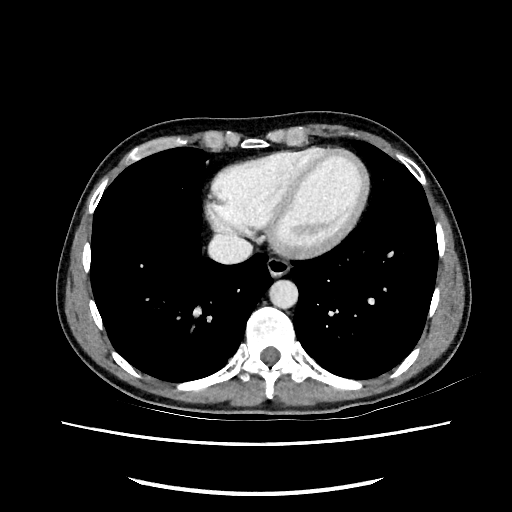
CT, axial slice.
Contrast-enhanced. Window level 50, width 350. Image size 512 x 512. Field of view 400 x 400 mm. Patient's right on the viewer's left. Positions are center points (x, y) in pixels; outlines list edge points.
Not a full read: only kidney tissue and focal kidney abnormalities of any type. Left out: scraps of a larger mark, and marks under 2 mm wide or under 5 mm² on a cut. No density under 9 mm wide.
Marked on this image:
No kidney is on this slice, which lies roughly 8 cm above the level of the kidneys.